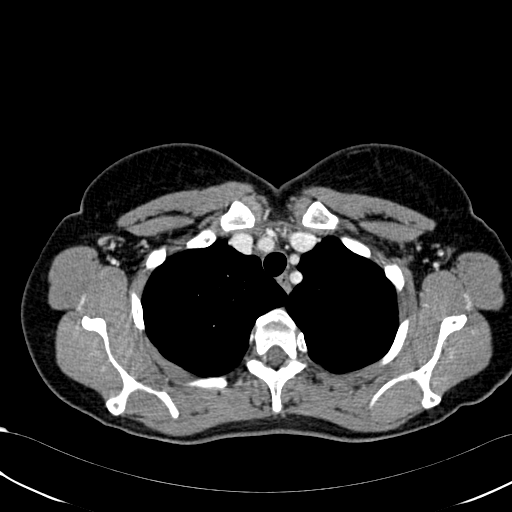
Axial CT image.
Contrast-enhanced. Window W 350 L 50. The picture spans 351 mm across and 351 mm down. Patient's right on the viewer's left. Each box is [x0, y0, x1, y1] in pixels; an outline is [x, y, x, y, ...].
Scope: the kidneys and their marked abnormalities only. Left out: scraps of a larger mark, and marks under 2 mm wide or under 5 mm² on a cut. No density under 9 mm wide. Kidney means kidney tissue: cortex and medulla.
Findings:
The slice lies above the level of the kidneys, by about 20 cm; no kidney tissue is cut.